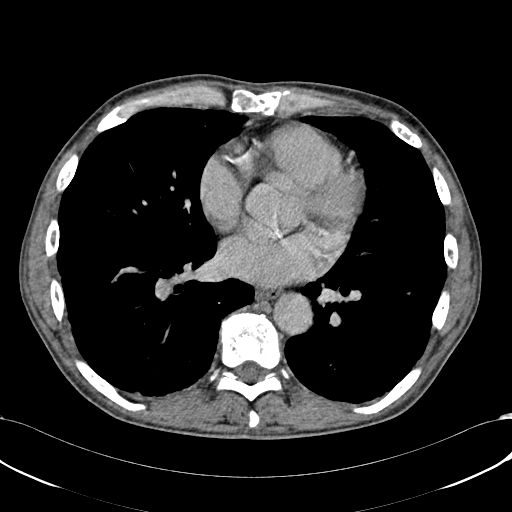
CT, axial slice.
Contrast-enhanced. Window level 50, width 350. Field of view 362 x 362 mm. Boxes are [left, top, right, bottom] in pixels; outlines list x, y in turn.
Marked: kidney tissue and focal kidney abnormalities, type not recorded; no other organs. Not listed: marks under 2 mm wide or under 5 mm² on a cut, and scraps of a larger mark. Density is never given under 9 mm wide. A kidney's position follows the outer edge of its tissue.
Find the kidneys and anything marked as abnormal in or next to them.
This slice is roughly 10 cm above the level of the kidneys and shows no kidney.